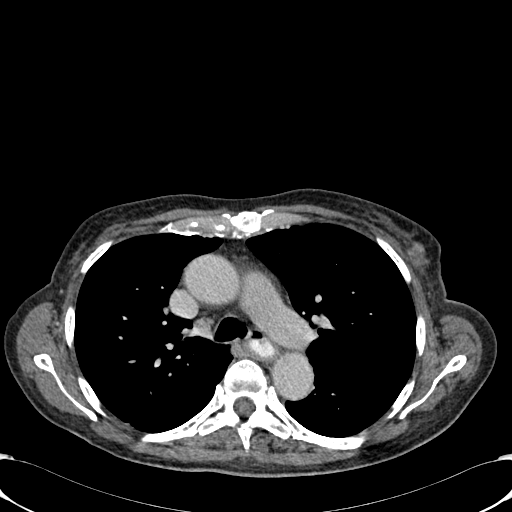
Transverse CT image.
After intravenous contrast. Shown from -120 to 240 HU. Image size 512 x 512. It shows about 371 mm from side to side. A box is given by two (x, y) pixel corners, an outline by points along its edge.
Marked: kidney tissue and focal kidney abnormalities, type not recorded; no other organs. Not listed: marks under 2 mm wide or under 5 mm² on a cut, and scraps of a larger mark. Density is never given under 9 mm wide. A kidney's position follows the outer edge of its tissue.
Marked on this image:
The slice lies above the level of the kidneys, by about 20 cm; no kidney tissue is cut.